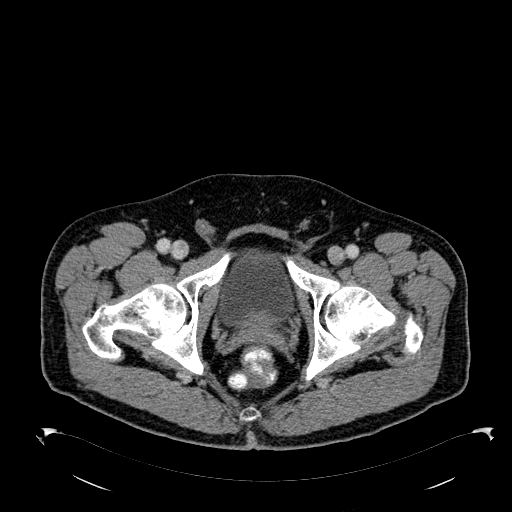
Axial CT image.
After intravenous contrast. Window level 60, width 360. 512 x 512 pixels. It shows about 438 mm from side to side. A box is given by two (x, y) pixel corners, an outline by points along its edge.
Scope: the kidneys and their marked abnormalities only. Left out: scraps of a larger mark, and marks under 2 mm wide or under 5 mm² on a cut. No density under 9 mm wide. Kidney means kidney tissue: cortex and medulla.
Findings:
This slice is about 17 cm below the level of the kidneys and shows no kidney.